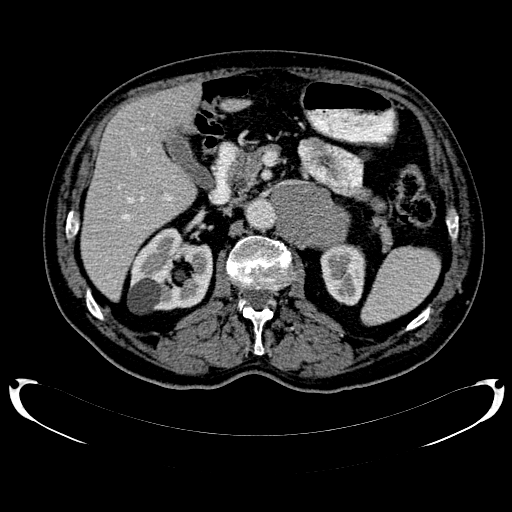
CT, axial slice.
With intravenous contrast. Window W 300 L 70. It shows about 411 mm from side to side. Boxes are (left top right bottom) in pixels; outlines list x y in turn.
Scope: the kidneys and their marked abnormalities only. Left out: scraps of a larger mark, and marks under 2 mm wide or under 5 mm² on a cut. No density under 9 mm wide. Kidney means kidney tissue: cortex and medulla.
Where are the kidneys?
Right kidney tissue: outline (165 229 177 230 180 234 181 241 176 261 173 261 172 258 172 259 171 283 173 285 179 284 183 278 189 275 191 269 184 261 183 256 185 250 190 245 207 245 211 252 212 273 205 296 197 304 186 308 152 311 154 306 160 301 162 288 155 281 148 277 137 283 132 288 129 287 129 284 132 276 132 268 137 256 155 236). Left kidney tissue: outline (341 245 351 245 356 247 360 251 365 260 365 279 361 299 354 306 346 306 345 304 337 302 328 290 323 276 321 266 322 255 328 250); the slice crosses its upper third.
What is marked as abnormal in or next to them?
3.1 x 2.6 cm lesion of the right kidney, posterolateral part, at (127 276 163 315); average density 10 HU, close to water in density.
No focal abnormality is marked in the left kidney on this image.